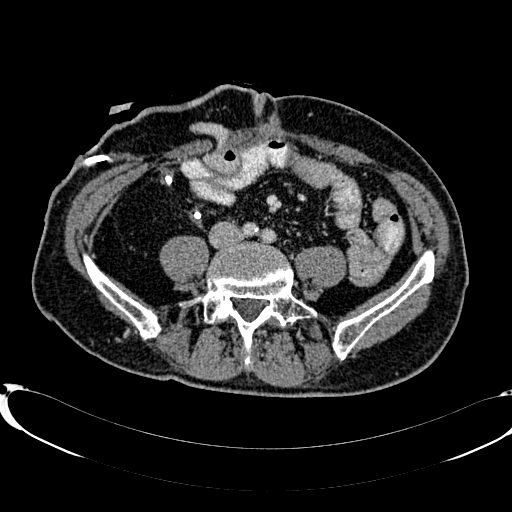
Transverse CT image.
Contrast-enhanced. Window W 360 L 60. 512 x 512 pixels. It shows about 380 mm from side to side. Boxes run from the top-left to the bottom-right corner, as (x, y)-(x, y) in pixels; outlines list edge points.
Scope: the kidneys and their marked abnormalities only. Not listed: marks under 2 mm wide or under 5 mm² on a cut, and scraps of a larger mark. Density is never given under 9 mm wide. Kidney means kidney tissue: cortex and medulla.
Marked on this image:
No kidney is on this slice, which lies less than 3 cm below the level of the kidney.